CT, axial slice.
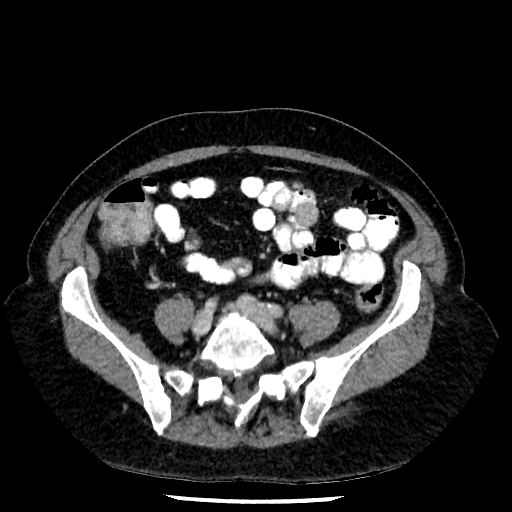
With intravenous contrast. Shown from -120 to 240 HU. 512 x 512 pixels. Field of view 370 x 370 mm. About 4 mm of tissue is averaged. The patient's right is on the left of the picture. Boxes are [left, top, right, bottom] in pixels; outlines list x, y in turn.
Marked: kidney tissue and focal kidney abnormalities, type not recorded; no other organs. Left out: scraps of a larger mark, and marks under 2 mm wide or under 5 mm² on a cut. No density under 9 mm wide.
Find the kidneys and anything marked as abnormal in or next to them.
This slice is roughly 3 cm below the level of the kidneys and shows no kidney.